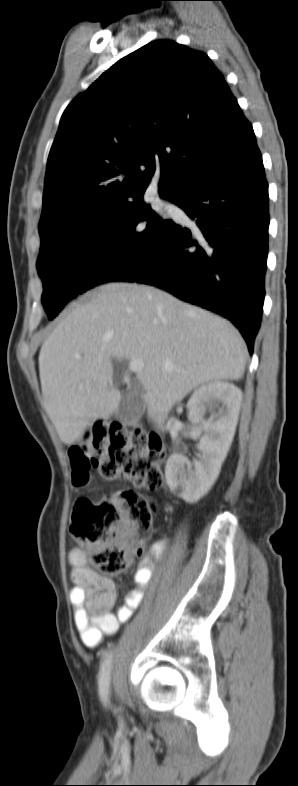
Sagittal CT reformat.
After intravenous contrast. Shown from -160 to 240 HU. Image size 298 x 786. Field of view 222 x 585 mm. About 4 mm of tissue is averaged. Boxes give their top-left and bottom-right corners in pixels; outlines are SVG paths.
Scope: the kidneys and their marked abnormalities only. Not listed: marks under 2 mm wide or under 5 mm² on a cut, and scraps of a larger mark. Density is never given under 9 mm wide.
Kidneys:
Right kidney tissue: x1=163 y1=380 x2=245 y2=504.
The right kidney has an abnormality of 0.9 x 0.6 cm, anterior lower pole, at x1=171 y1=484 x2=184 y2=497.